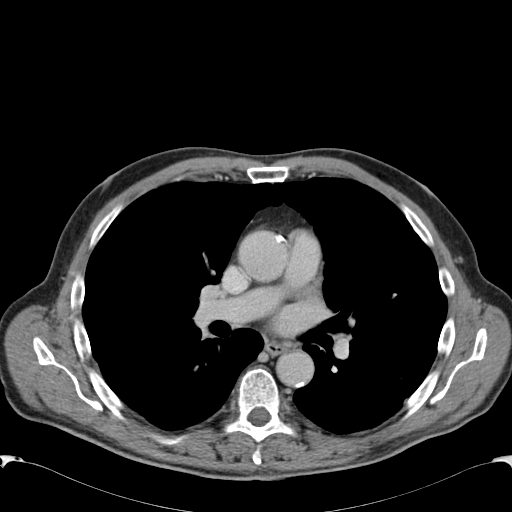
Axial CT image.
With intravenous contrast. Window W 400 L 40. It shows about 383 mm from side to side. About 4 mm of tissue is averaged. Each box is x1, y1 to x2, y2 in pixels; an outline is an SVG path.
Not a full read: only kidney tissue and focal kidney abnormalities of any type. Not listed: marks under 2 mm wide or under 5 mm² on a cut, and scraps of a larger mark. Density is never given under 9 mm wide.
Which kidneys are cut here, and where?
This slice is about 13 cm above the level of the kidneys and shows no kidney.
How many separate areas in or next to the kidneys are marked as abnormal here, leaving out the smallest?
None.